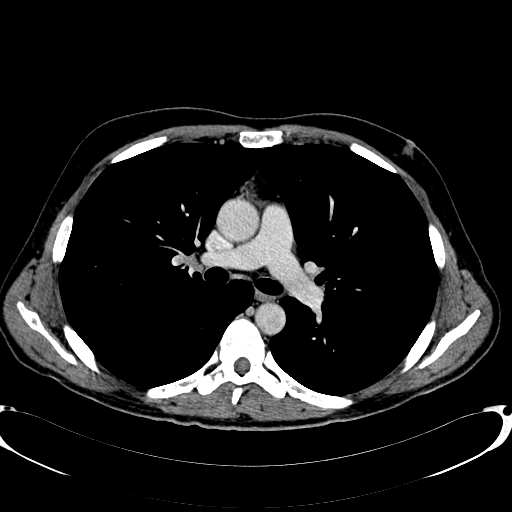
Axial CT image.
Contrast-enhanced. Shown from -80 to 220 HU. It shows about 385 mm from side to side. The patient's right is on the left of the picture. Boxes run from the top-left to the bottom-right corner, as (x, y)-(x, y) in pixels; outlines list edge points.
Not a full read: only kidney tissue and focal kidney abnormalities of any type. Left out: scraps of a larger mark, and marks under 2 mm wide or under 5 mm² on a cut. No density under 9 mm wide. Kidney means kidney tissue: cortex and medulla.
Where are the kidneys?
No kidney is on this slice, which lies about 18 cm above the level of the kidneys.
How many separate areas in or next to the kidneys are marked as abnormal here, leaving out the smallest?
None.